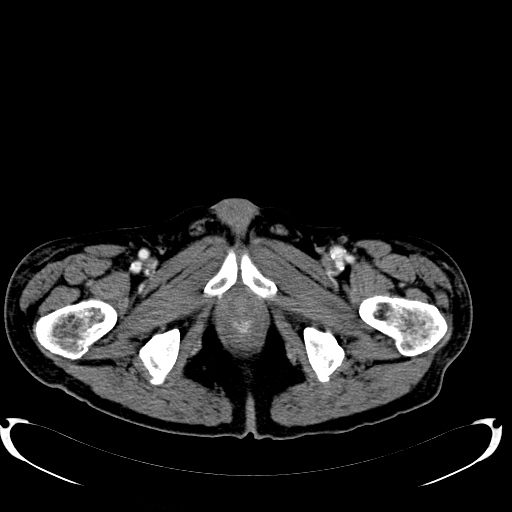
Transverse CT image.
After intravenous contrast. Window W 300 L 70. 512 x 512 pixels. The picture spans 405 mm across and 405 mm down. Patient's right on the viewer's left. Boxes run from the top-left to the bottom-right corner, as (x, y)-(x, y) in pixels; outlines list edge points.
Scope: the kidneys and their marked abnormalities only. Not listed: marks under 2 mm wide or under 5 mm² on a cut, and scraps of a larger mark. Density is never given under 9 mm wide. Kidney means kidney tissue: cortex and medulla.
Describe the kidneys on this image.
No kidney is on this slice, which lies roughly 19 cm below the level of the kidney.